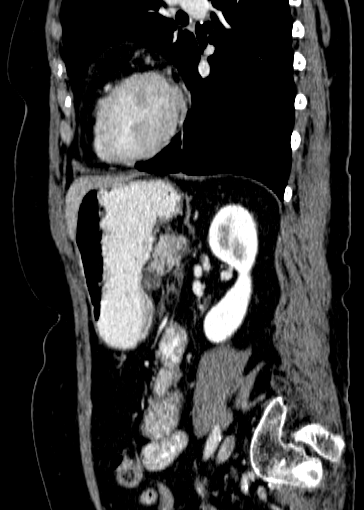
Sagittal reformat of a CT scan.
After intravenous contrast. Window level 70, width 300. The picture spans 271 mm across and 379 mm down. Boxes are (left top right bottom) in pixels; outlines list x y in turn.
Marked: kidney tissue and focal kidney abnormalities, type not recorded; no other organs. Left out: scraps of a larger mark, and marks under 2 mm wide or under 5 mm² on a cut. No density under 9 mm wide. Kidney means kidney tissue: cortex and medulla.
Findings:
Left kidney (202 202 260 345).
No abnormality is recorded in the left kidney on this cut.